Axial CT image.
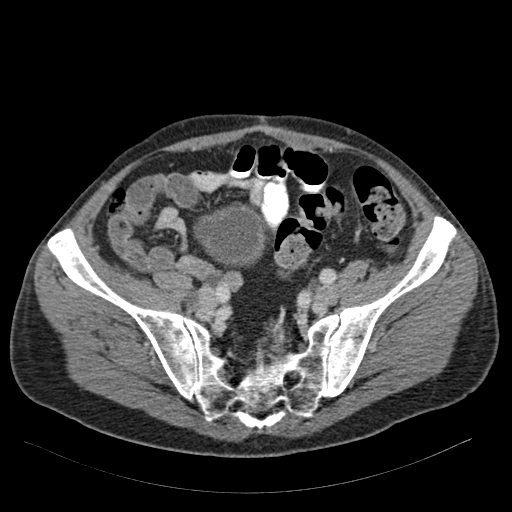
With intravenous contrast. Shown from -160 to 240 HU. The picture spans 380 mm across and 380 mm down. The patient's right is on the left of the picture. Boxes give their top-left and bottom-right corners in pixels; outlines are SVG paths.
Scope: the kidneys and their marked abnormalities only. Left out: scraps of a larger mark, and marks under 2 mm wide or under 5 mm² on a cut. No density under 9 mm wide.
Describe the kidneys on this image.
This slice is roughly 8 cm below the level of the kidneys and shows no kidney.